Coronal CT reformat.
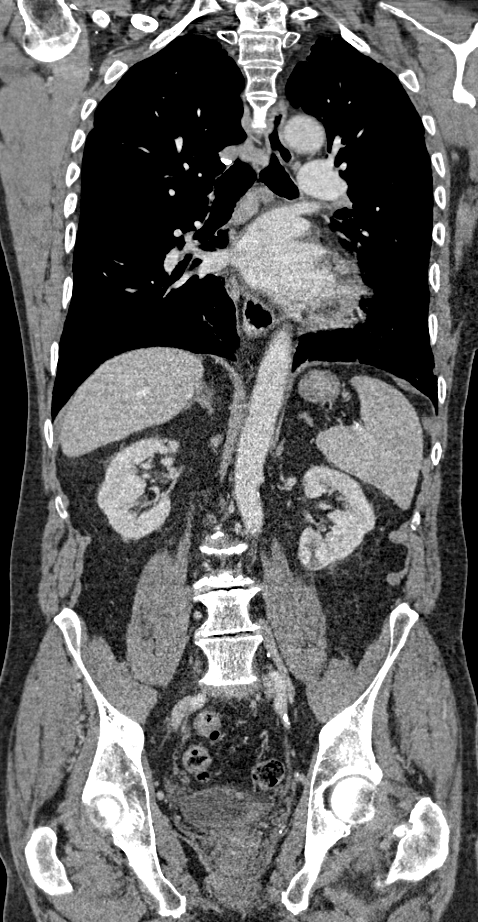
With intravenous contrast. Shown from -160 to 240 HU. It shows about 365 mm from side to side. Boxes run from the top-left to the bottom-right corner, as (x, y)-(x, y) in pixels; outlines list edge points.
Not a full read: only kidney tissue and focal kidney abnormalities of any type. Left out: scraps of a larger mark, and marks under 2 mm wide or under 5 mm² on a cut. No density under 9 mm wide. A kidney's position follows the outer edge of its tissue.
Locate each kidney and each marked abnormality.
Right kidney tissue: (95, 437)-(178, 542). Left kidney tissue: outline (312, 467) (328, 467) (334, 470) (338, 470) (357, 482) (375, 516) (374, 527) (365, 536) (365, 538) (357, 549) (345, 558) (338, 560) (334, 563) (330, 563) (330, 560) (333, 558) (332, 546) (321, 538) (310, 538) (303, 544) (300, 544) (300, 536) (304, 529) (306, 528) (312, 528) (324, 537) (326, 537) (333, 527) (333, 523) (329, 519) (329, 515) (335, 510) (343, 511) (346, 509) (346, 502) (338, 492) (327, 492) (316, 498) (307, 497) (304, 484) (306, 482) (306, 473).
The left kidney has a focal abnormality of 28 by 25 mm, medial part, outline (317, 537) (322, 538) (332, 545) (333, 560) (331, 560) (329, 564) (322, 570) (308, 570) (305, 569) (301, 565) (298, 559) (299, 546) (309, 538); about 100 HU inside.
No focal abnormality is marked in the right kidney on this image.